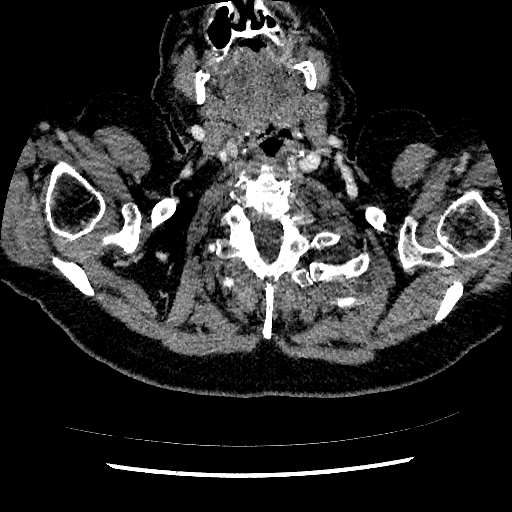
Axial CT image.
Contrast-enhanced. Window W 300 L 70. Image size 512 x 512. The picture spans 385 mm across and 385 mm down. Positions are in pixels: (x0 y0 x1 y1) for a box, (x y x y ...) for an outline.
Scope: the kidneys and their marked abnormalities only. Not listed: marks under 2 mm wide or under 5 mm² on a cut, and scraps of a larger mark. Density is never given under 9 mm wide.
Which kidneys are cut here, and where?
No kidney is on this slice, which lies roughly 21 cm above the level of the kidneys.
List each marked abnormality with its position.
None.